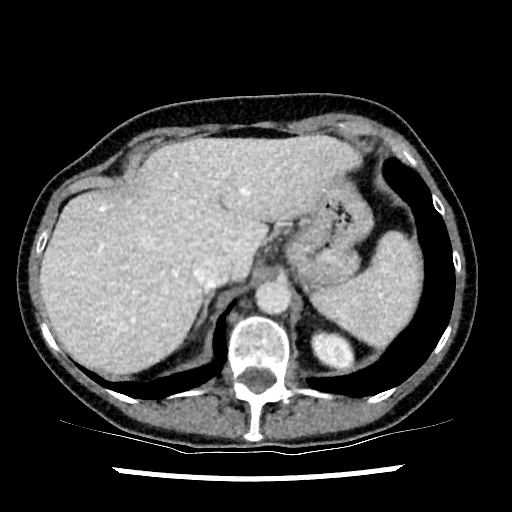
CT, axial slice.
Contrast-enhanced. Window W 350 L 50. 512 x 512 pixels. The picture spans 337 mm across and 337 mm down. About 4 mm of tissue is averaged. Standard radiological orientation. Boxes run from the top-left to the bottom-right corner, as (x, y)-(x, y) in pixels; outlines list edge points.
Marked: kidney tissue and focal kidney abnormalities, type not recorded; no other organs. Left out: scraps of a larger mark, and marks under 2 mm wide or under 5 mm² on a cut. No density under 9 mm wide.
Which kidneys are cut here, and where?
No right kidney on this image. Left kidney tissue: outline (318, 334) (328, 334) (329, 336) (339, 336) (342, 337) (344, 340) (346, 340) (348, 342) (349, 347) (351, 348) (352, 353) (354, 354) (354, 363) (349, 368) (340, 369) (334, 368) (333, 366) (327, 365) (326, 363) (322, 362) (316, 356) (316, 353) (314, 352) (313, 349) (314, 336) (317, 336), cut through its upper pole.
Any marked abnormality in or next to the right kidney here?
No.
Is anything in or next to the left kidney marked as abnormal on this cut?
No. The left kidney shows no marked abnormality here.